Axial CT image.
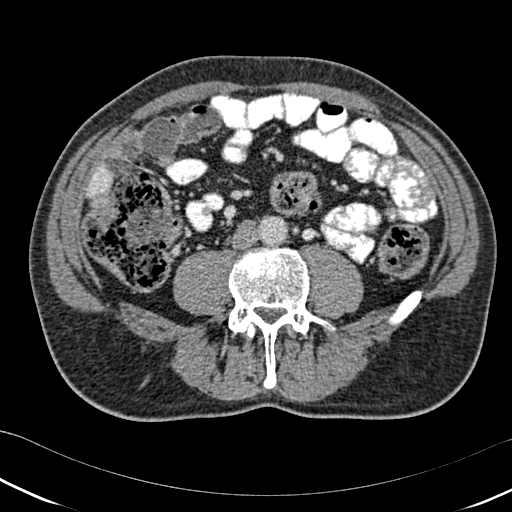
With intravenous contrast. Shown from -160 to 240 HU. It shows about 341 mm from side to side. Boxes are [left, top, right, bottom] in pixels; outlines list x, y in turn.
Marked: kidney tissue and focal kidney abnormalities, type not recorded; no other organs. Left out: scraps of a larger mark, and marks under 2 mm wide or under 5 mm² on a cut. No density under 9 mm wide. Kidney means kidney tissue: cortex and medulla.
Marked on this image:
The slice lies below the level of the kidneys, by less than 3 cm; no kidney tissue is cut.